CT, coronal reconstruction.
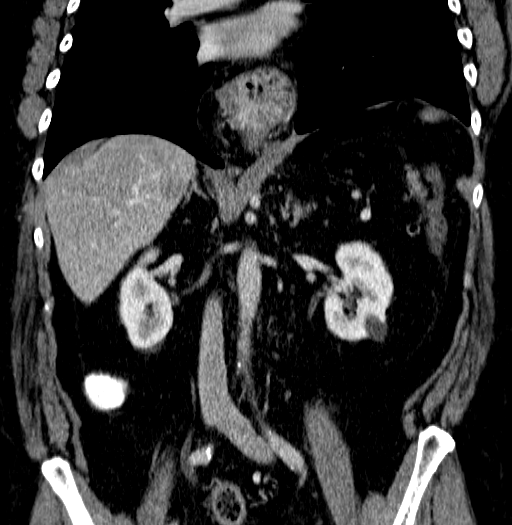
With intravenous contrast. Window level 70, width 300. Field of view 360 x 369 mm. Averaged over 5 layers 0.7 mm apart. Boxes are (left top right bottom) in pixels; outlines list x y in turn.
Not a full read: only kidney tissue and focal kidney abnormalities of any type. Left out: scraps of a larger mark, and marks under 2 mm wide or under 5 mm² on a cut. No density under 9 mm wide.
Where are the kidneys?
Right kidney tissue: (117 248 175 354). Left kidney tissue: outline (356 242 369 245 381 257 393 281 393 294 385 312 386 323 385 324 381 322 377 317 369 314 365 320 365 328 370 336 360 341 346 341 338 337 330 330 326 321 325 300 334 284 340 281 344 276 342 271 337 264 336 254 338 248 342 244).
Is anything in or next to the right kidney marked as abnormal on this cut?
None to list on this cut.
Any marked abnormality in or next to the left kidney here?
Yes. 21 by 15 mm lesion of the left kidney, lateral lower third, at (363 313 389 342); attenuation near 15 HU, lower than the kidney tissue beside it (about 160 HU).